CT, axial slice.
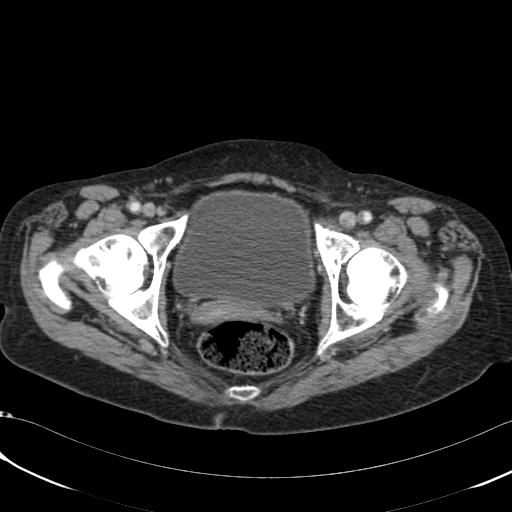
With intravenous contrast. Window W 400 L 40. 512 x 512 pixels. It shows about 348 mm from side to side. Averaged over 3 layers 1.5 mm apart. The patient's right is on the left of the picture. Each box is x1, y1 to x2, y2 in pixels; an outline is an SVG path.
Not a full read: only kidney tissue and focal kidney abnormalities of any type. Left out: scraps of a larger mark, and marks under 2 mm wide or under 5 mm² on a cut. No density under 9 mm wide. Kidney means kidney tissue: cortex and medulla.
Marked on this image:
No kidney is on this slice, which lies roughly 15 cm below the level of the kidneys.